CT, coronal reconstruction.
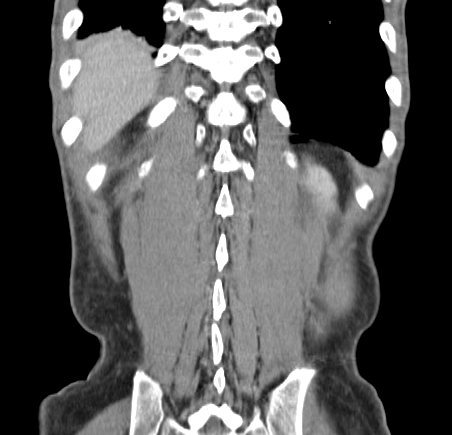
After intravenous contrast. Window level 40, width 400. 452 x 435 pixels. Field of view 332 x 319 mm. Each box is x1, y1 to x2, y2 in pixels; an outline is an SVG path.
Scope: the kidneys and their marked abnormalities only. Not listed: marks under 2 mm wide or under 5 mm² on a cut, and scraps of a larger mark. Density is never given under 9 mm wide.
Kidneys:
No right kidney on this image. Left kidney tissue: x1=303 y1=157 x2=338 y2=215.
No abnormality is recorded in the left kidney on this cut.